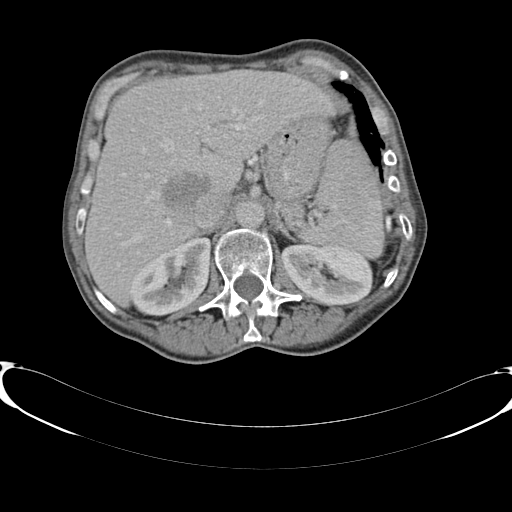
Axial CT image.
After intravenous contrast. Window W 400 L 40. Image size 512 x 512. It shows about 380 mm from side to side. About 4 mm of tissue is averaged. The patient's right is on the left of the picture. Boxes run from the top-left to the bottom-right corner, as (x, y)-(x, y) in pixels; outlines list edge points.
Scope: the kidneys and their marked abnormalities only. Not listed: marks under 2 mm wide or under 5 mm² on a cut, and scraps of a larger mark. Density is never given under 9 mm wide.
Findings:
Right kidney tissue: outline (197, 237) (207, 238) (210, 243) (209, 278) (205, 290) (199, 295) (195, 302) (186, 307) (185, 309) (176, 311) (175, 313) (166, 315) (148, 315) (141, 311) (129, 298) (129, 288) (131, 287) (132, 280) (139, 273) (141, 268) (145, 267) (151, 260) (161, 255) (162, 253) (167, 252) (175, 247) (178, 247) (179, 245) (184, 244) (187, 241), cut through its upper third. Left kidney tissue: outline (293, 245) (312, 245) (318, 248) (344, 248) (347, 251) (356, 253) (357, 255) (361, 256) (363, 259) (368, 261) (371, 265) (371, 291) (364, 299) (362, 299) (360, 302) (354, 303) (353, 305) (323, 305) (317, 300) (309, 298) (304, 292) (296, 286) (290, 273) (287, 269) (286, 270) (286, 267) (284, 266) (284, 261) (282, 260) (282, 252) (284, 249) (291, 247), at the level of its upper third.
The left kidney shows no marked abnormality here.